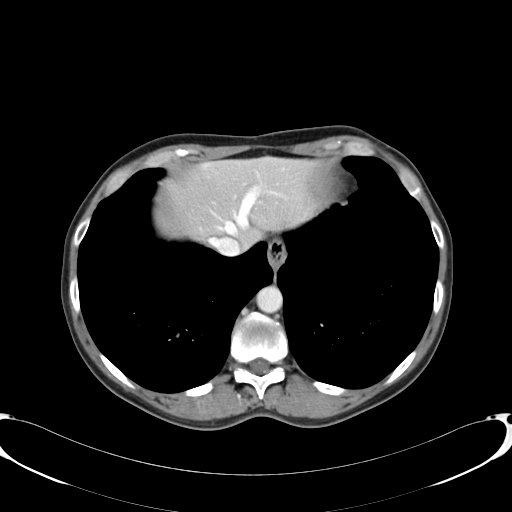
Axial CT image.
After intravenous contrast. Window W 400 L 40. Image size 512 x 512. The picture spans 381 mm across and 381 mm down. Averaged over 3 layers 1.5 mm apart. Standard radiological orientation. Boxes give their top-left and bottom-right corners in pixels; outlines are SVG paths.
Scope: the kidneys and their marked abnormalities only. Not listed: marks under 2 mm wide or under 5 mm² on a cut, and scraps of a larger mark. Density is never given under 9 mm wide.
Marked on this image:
This slice is roughly 3 cm above the level of the kidneys and shows no kidney.